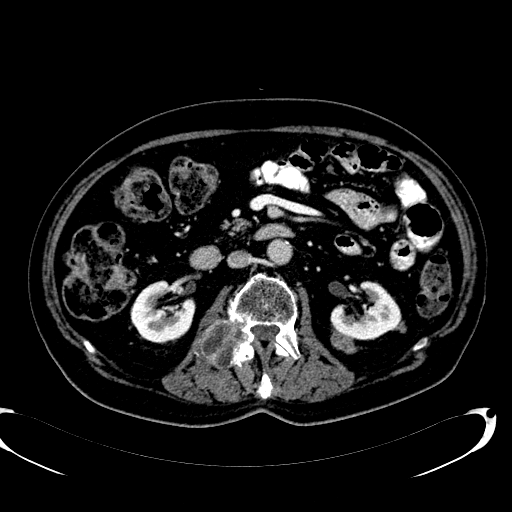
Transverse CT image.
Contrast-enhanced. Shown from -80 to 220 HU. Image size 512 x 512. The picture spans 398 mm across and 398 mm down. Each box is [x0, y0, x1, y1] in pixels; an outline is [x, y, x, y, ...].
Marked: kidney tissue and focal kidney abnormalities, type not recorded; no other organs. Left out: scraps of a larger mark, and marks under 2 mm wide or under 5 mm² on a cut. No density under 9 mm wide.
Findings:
Right kidney tissue: [129, 279, 197, 345]; the slice crosses its interpolar region. Left kidney tissue: outline [365, 281, 372, 281, 379, 284, 392, 296, 400, 310, 401, 321, 396, 327, 379, 337, 370, 340, 357, 340, 346, 336, 338, 331, 331, 321, 331, 314, 333, 309, 339, 304, 342, 304, 347, 313, 353, 316, 355, 319, 356, 319, 359, 316, 365, 315, 367, 313, 368, 308, 375, 304, 372, 298, 360, 289, 360, 285].
- Abnormality of the left kidney, posteromedial part, 2.5 x 1.5 cm, outline [333, 327, 339, 332, 342, 333, 343, 335, 347, 337, 350, 337, 353, 340, 353, 343, 356, 347, 354, 353, 347, 354, 344, 351, 333, 347, 331, 345, 331, 339, 332, 338, 331, 331]; attenuation near 55 HU, lower than the kidney tissue beside it (about 185 HU).
- Abnormality of the left kidney, lateral part, 1.0 x 0.9 cm, at [394, 320, 408, 335].
The right kidney shows no marked abnormality here.